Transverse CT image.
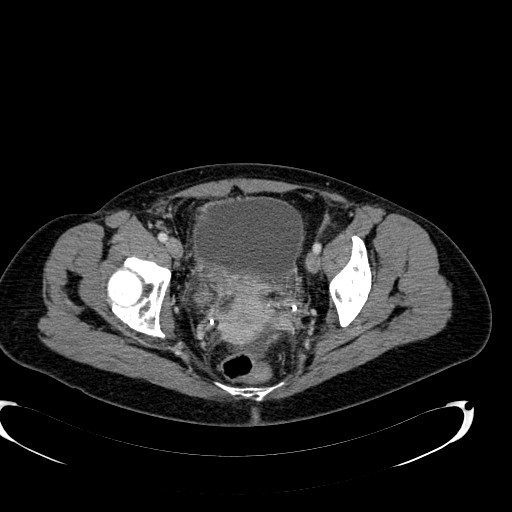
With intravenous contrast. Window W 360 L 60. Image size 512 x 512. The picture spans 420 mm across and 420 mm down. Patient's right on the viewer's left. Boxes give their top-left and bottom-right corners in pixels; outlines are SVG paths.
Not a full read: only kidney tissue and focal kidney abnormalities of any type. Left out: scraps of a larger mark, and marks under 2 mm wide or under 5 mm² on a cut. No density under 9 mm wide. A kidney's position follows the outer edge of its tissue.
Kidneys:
This slice is about 15 cm below the level of the kidneys and shows no kidney.